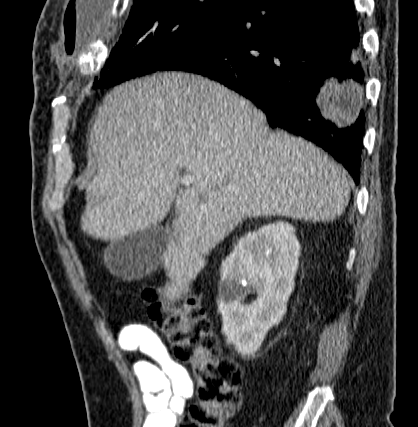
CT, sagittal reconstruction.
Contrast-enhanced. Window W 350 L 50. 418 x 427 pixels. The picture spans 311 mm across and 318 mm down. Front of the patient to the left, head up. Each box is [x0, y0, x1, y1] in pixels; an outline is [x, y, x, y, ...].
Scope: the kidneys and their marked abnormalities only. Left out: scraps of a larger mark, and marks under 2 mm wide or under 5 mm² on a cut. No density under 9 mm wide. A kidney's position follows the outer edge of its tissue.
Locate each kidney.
Right kidney tissue: outline [274, 220, 285, 220, 293, 224, 293, 227, 296, 233, 294, 235, 297, 236, 301, 244, 298, 272, 293, 279, 295, 284, 289, 299, 285, 316, 279, 323, 272, 328, 259, 349, 253, 355, 242, 355, 231, 343, 225, 340, 222, 328, 222, 318, 217, 310, 217, 301, 223, 300, 225, 302, 230, 302, 232, 300, 237, 300, 243, 295, 244, 288, 236, 282, 224, 282, 220, 284, 220, 266, 223, 260, 233, 249, 235, 244, 239, 242, 244, 236, 266, 224, 269, 224].
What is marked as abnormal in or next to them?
- 20 x 16 mm lesion of the right kidney, anterior part, at [216, 281, 245, 303]; mean about 20 HU, lower than the kidney tissue beside it (about 85 HU).